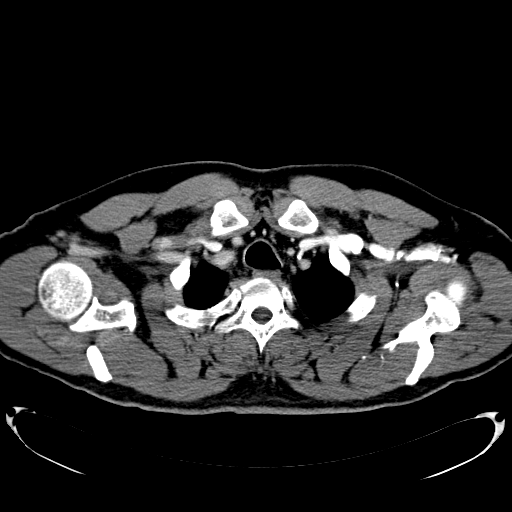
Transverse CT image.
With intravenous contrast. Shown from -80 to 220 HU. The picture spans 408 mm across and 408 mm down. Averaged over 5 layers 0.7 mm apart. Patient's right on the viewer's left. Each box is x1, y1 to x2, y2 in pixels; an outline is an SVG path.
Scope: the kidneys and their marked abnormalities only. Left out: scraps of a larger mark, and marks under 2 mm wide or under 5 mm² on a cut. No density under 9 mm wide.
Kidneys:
The slice lies above the level of the kidneys, by about 29 cm; no kidney tissue is cut.